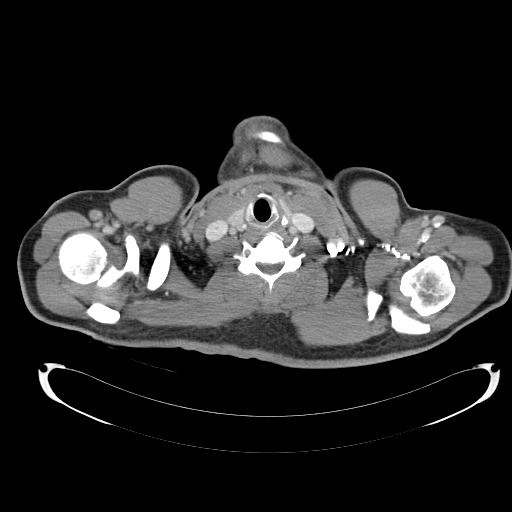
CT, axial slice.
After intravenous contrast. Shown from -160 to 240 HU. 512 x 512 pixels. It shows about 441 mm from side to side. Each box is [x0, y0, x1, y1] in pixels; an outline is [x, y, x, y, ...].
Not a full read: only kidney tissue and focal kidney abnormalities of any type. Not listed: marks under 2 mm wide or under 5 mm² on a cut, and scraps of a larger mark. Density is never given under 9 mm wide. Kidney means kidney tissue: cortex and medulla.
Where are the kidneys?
No kidney is on this slice, which lies roughly 27 cm above the level of the kidneys.
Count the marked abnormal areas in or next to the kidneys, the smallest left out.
None.